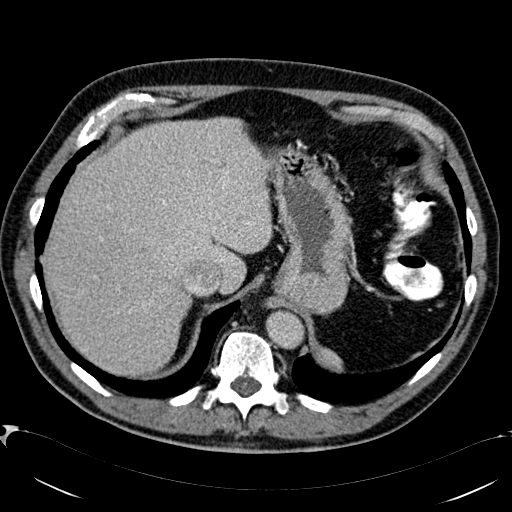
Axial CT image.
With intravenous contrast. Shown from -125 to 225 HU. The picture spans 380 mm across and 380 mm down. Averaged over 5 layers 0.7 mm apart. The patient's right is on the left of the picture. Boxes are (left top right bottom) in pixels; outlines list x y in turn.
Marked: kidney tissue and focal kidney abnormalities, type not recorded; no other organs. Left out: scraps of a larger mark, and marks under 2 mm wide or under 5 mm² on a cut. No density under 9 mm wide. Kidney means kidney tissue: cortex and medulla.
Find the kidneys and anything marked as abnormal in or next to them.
This slice is roughly 3 cm above the level of the kidney and shows no kidney.